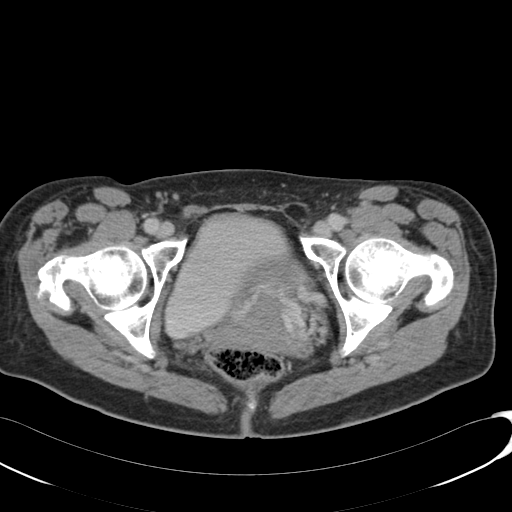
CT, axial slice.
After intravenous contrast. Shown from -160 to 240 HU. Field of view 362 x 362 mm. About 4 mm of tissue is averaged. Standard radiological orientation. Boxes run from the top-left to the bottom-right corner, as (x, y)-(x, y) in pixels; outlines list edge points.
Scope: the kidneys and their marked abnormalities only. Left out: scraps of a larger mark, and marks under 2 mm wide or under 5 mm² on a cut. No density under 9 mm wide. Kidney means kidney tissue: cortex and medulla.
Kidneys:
This slice is roughly 20 cm below the level of the kidneys and shows no kidney.